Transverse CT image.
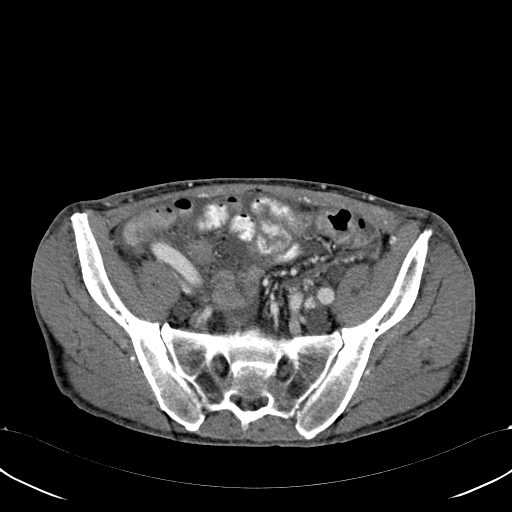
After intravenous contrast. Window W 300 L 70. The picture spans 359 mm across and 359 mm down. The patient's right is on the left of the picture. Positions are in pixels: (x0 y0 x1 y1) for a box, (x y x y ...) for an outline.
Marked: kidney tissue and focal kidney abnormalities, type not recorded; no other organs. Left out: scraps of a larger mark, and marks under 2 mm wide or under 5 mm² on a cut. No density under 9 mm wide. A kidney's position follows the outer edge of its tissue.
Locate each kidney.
The slice lies below the level of the kidney, by about 8 cm; no kidney tissue is cut.
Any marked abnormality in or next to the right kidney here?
No.
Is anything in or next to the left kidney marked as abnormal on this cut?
No.